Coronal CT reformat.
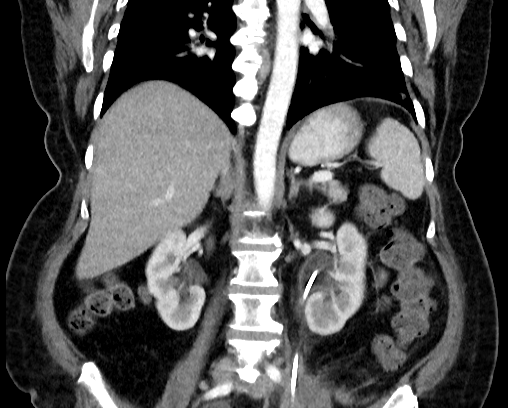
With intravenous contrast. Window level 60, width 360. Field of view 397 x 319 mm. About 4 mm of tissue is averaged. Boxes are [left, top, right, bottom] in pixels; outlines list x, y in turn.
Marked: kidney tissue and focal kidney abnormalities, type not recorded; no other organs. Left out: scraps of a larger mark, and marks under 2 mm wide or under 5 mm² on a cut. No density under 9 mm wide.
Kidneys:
Right kidney tissue: [144, 229, 207, 333]. Left kidney tissue: in two parts, outline [343, 224, 351, 224, 355, 226, 366, 241, 367, 253, 365, 266, 364, 297, 360, 307, 346, 322, 342, 329, 332, 335, 320, 336, 311, 333, 307, 328, 305, 320, 307, 308, 306, 301, 307, 299, 320, 291, 326, 290, 334, 285, 334, 273, 338, 267, 340, 260, 340, 254, 337, 247, 337, 233, 339, 228] and outline [317, 210, 329, 211, 333, 215, 333, 223, 329, 227, 318, 228, 313, 224, 312, 215].
No focal lesion is recorded in either kidney on this cut.